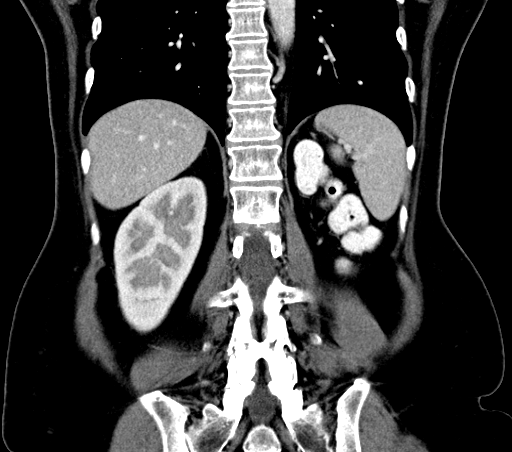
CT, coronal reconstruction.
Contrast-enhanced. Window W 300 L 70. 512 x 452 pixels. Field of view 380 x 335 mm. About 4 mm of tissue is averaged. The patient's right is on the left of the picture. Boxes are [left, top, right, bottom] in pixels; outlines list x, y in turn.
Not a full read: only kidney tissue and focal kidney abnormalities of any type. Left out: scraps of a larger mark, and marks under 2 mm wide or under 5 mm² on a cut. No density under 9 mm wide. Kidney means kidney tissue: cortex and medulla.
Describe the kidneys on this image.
The right renal parenchyma is at [112, 175, 211, 334]. No left kidney on this image.
No lesion is recorded in the right kidney on this cut.